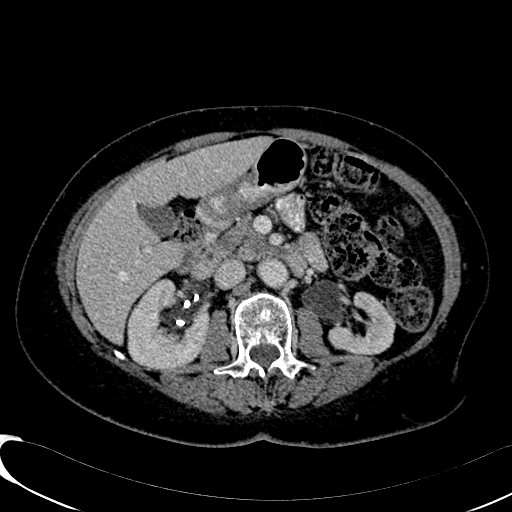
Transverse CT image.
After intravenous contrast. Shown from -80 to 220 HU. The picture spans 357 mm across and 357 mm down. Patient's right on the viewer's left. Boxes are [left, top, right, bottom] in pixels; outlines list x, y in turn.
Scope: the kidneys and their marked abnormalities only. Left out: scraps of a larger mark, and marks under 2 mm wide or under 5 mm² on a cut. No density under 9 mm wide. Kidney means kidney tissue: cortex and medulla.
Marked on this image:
The right renal parenchyma is at [126, 278, 211, 372], cut through its mid portion. Left kidney [326, 291, 398, 356]; the slice crosses its mid portion.
No focal abnormality is recorded in either kidney on this cut.